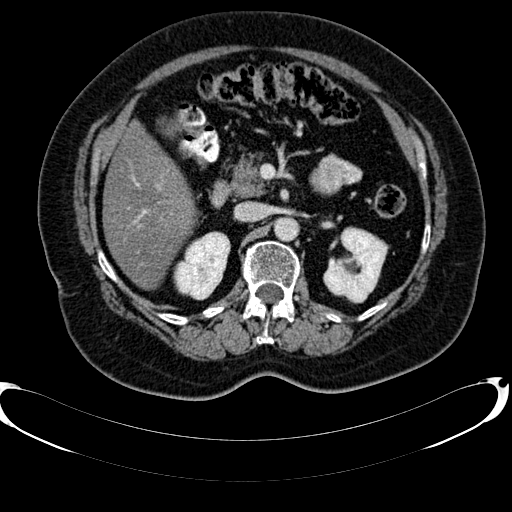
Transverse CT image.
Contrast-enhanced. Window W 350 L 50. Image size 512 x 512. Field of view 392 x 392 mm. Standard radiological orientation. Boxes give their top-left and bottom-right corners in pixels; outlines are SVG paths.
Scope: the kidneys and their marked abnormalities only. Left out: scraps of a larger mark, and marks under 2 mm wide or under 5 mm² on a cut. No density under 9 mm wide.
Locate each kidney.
Right kidney x1=173 y1=230 x2=232 y2=302, at the level of its upper third. The left renal parenchyma is at x1=322 y1=226 x2=389 y2=304; the slice crosses its middle third.
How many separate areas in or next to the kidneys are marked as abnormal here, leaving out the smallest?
None.
No focal abnormality is marked in either kidney on this image.